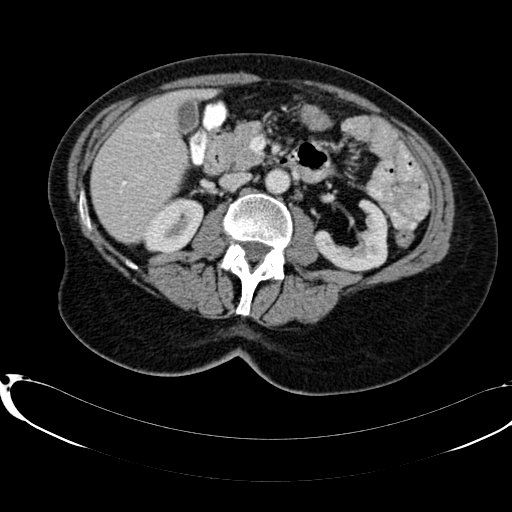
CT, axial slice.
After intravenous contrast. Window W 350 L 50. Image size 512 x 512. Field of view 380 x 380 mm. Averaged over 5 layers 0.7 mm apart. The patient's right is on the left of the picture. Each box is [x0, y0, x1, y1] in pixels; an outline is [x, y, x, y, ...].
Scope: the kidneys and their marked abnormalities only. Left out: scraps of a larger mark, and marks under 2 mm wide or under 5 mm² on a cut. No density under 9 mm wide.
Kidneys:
Right kidney [145, 197, 205, 254], cut through its upper pole. Left kidney [313, 199, 390, 274]; the slice crosses its mid portion.
No focal abnormality is marked in either kidney on this image.